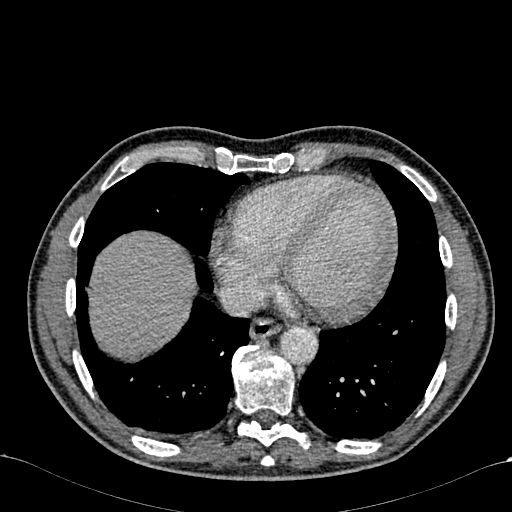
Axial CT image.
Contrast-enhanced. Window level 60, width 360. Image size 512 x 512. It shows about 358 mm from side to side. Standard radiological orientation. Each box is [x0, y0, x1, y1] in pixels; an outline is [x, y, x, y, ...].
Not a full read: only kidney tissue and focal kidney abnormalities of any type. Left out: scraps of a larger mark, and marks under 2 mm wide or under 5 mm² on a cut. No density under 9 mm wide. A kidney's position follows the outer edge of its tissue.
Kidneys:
No kidney is on this slice, which lies roughly 8 cm above the level of the kidney.